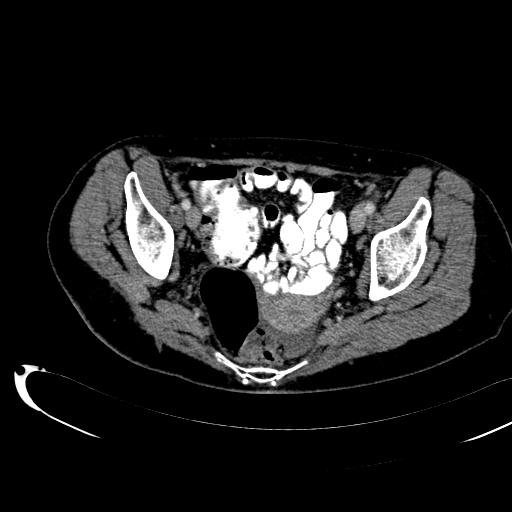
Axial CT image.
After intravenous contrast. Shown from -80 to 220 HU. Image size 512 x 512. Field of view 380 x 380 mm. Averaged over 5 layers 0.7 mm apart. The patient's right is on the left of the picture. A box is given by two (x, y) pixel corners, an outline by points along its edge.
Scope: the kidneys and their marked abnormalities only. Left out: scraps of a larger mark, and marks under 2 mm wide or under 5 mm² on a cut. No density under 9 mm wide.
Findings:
This slice is roughly 16 cm below the level of the kidneys and shows no kidney.